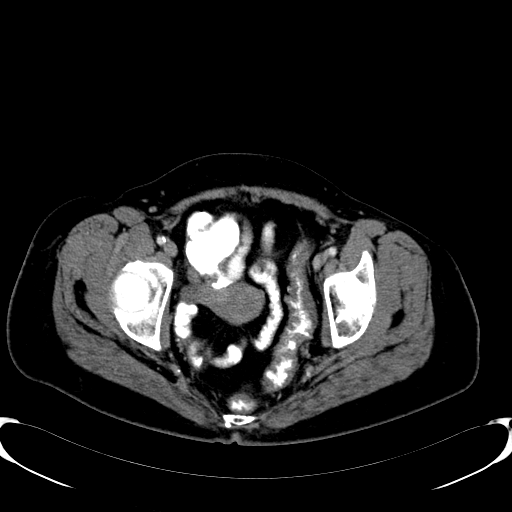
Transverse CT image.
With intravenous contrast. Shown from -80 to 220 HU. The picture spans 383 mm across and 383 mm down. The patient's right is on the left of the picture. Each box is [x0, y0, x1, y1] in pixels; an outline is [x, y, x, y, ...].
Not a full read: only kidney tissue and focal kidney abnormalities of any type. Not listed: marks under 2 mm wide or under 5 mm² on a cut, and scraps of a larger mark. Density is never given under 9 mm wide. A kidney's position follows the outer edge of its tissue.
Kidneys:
No kidney is on this slice, which lies about 14 cm below the level of the kidneys.